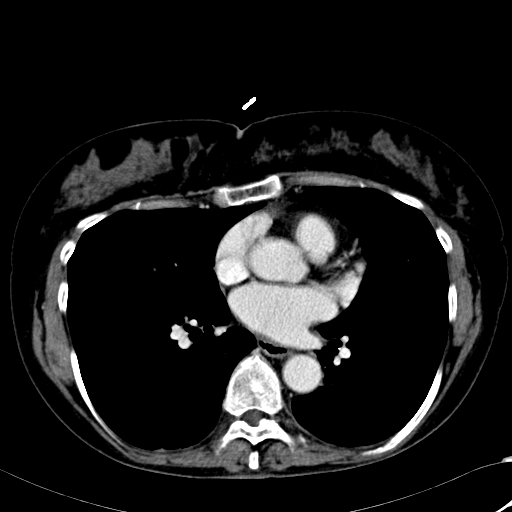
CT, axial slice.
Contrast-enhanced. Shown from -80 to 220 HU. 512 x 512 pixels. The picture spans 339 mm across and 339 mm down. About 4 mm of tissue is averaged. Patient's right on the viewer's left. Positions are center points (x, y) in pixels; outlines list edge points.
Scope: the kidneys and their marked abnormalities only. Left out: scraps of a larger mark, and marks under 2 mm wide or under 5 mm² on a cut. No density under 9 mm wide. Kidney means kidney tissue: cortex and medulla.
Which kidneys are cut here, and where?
The slice lies above the level of the kidney, by about 11 cm; no kidney tissue is cut.
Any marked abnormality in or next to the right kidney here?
No.
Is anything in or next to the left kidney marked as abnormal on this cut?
No.